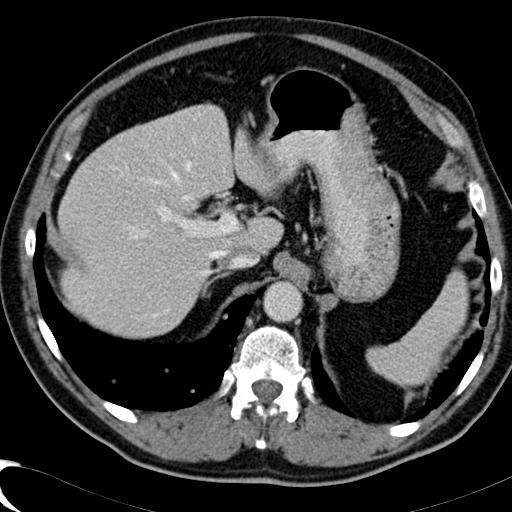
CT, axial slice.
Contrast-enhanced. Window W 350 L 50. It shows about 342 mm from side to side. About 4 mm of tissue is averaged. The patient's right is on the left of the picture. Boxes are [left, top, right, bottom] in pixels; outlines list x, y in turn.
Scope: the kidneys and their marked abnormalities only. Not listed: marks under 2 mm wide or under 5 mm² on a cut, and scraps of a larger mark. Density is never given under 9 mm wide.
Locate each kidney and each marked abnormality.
No kidney is on this slice, which lies less than 3 cm above the level of the kidneys.